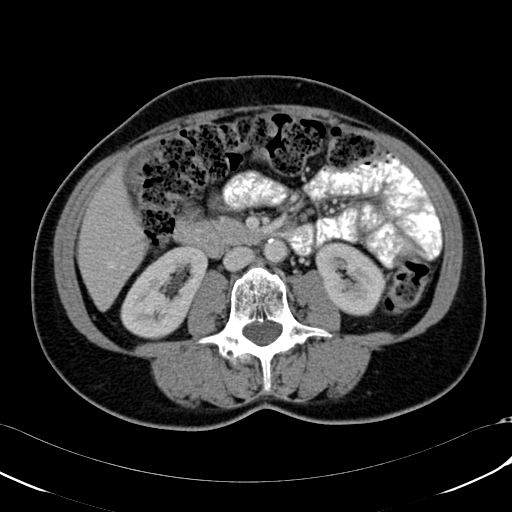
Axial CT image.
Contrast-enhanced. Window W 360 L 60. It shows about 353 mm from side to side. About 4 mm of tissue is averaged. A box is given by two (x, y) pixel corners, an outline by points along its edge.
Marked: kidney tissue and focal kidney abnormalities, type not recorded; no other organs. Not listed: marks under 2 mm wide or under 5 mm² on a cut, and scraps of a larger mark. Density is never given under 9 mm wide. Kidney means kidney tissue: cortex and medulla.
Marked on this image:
The right renal parenchyma is at (119, 245)-(209, 339). Left kidney tissue: (314, 242)-(387, 317), cut through its lower pole.
No lesion is recorded in either kidney on this cut.